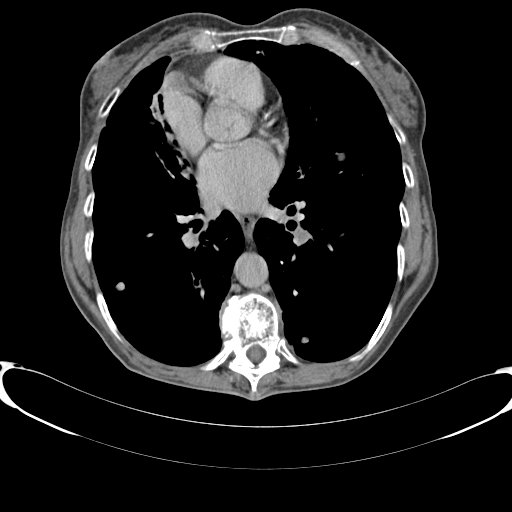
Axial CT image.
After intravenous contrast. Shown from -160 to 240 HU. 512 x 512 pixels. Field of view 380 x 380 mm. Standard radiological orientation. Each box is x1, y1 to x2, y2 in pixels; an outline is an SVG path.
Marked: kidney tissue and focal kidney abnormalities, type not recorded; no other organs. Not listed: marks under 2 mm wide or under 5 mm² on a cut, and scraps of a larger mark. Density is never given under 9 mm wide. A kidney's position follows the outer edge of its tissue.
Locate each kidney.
This slice is roughly 6 cm above the level of the kidneys and shows no kidney.
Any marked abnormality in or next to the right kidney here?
No.
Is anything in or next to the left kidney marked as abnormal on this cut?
No.